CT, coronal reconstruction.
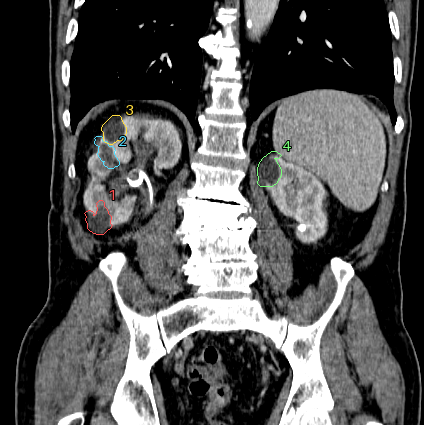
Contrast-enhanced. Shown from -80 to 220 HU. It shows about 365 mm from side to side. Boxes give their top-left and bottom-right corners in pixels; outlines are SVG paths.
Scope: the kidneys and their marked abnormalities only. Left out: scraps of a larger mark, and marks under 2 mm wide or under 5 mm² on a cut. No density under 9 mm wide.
Right kidney tissue: in two parts, outline M96 144L101 145L100 155L103 160H107L105 164L109 167H113L116 165L117 167L112 171L109 180L104 183L110 199L119 200L121 198H124L126 195L131 194L135 195L136 197V206L132 219L119 227H112L109 224L110 217L107 214L106 210L102 207V202L99 203V211L96 217H93L92 214L86 210V207L84 205L83 193L91 176L90 172L88 170V162Z and outline M126 113H145L150 117L167 118L176 123V126L180 132L182 148L180 157L175 167L172 169H156L155 155L157 148L143 134H140L133 141L130 142V158L127 160L128 162L119 166L118 165V162L112 155L114 151L111 148H109L106 143H102L99 136L104 131L105 139L110 143H112L116 139H121L125 133V129L120 120V115H124Z. Left kidney tissue: outline M273 157H282L294 164L307 169L316 176L323 186L325 190V199L327 201L325 205V208L328 214L329 223L327 227V232L322 239L316 242H312L310 244H305L297 240L295 238V229L298 227L297 223L293 219L288 218L282 214V212L276 207L274 201L267 192L265 185L273 184L280 174V170Z.
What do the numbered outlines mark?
1. Focal lesion of the right kidney, lateral part, 2.7 x 2.3 cm, average density 0 HU, darker than the nearby kidney tissue (about 85 HU).
2. Focal lesion of the right kidney, 2.9 x 1.4 cm, average density 20 HU, hypodense to the adjacent parenchyma (95 HU).
3. 2.4 x 1.9 cm focal lesion of the right kidney, lateral part, average density 0 HU, hypodense to the adjacent parenchyma (115 HU).
4. 3.0 x 1.9 cm focal lesion of the left kidney, medial upper pole, mean about 0 HU, lower than the kidney tissue beside it (about 105 HU).